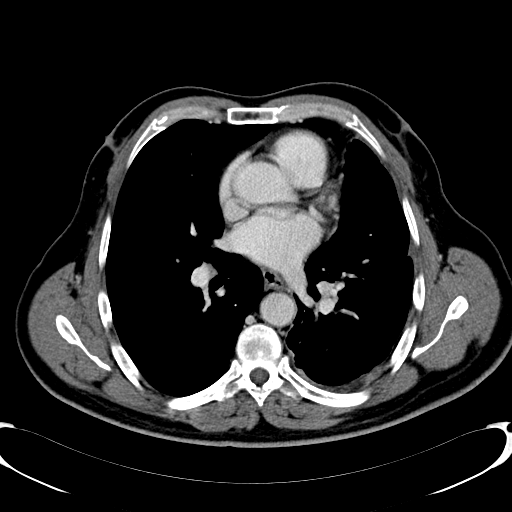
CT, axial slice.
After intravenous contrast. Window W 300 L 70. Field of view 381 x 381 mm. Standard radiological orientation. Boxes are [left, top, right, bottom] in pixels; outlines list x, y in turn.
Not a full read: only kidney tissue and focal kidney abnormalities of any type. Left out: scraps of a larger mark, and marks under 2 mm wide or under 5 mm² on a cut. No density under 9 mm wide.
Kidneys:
No kidney is on this slice, which lies about 15 cm above the level of the kidneys.